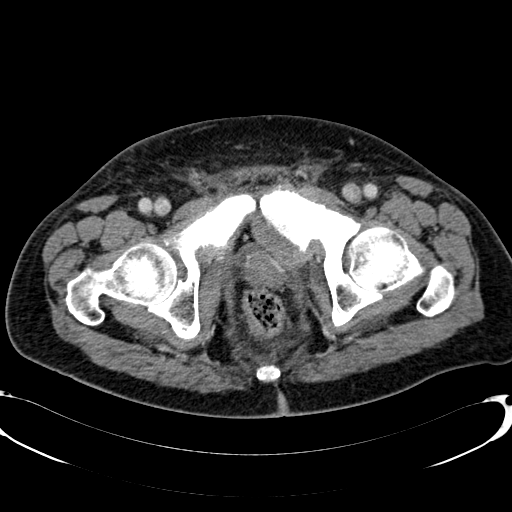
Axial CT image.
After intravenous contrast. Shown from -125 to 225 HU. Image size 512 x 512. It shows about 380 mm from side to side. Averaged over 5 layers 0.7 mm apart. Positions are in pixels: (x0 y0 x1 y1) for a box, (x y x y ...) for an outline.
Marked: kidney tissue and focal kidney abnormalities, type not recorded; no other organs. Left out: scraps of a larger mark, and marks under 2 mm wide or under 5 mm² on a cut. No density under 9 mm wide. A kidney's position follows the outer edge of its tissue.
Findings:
No kidney is on this slice, which lies about 18 cm below the level of the kidneys.